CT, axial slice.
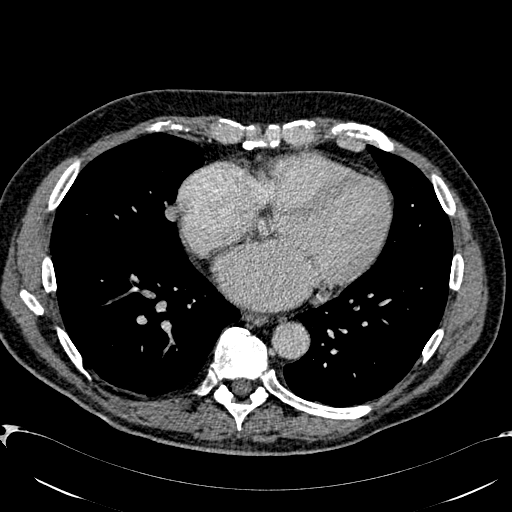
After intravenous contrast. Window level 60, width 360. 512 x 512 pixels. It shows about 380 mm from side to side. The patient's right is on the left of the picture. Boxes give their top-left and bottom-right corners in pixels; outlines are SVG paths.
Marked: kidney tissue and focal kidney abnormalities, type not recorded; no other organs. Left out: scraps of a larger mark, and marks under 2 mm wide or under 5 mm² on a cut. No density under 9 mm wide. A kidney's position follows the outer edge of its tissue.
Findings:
This slice is about 11 cm above the level of the kidney and shows no kidney.